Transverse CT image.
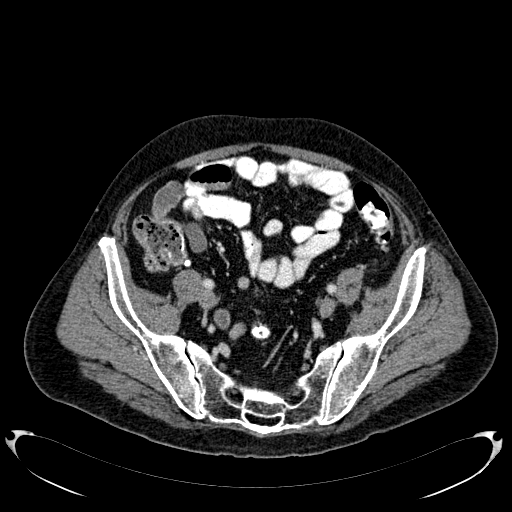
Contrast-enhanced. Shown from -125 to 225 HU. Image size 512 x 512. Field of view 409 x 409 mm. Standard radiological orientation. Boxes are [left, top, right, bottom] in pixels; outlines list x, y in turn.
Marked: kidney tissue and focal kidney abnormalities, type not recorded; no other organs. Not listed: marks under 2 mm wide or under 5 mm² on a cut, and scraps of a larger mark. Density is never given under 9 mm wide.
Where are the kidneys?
No kidney is on this slice, which lies roughly 10 cm below the level of the kidneys.
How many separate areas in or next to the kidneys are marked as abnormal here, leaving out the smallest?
None.